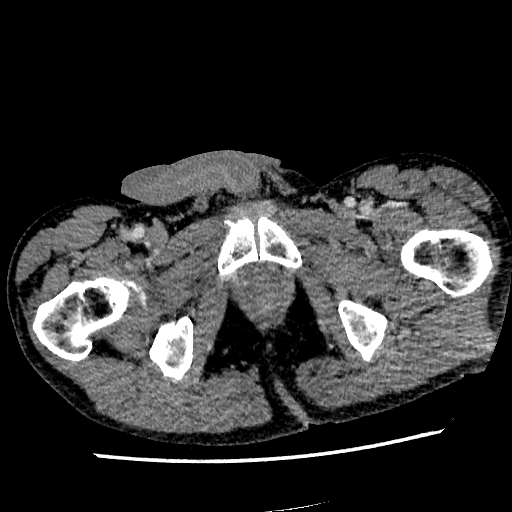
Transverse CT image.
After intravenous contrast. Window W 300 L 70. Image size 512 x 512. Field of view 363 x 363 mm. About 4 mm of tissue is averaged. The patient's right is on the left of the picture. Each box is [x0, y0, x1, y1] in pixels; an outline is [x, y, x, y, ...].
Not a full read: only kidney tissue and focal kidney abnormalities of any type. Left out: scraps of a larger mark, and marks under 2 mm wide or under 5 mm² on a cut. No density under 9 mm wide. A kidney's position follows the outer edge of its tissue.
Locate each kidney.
This slice is about 18 cm below the level of the kidneys and shows no kidney.
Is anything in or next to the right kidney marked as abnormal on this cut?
No.
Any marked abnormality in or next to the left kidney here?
No.